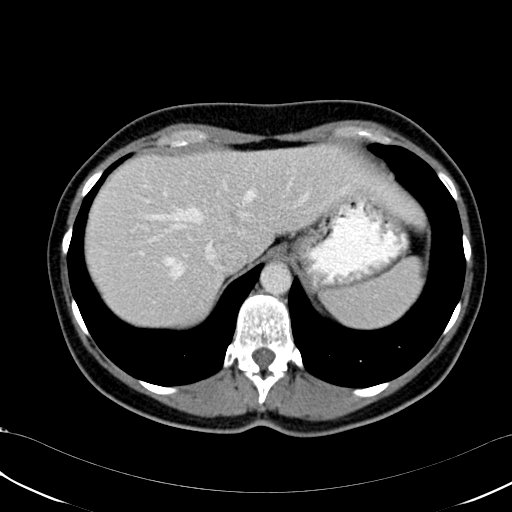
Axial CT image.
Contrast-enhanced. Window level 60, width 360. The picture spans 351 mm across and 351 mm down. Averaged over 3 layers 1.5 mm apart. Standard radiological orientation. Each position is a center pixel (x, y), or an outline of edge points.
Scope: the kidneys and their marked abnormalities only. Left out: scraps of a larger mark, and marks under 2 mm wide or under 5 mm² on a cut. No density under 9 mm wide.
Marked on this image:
The slice lies above the level of the kidneys, by less than 3 cm; no kidney tissue is cut.